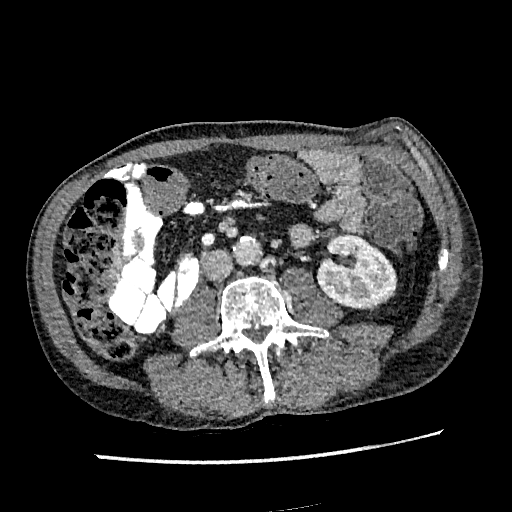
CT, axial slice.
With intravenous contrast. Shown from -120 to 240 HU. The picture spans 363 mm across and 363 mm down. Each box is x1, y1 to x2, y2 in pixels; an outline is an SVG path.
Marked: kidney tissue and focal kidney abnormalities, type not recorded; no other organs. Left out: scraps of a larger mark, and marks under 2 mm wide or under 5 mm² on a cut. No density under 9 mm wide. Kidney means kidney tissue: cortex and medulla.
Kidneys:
The right kidney is not seen on this cut. Left kidney tissue: x1=315 y1=234 x2=398 y2=311; the slice crosses its middle third.
No focal abnormality is marked in the left kidney on this image.